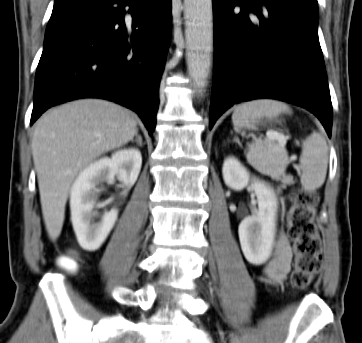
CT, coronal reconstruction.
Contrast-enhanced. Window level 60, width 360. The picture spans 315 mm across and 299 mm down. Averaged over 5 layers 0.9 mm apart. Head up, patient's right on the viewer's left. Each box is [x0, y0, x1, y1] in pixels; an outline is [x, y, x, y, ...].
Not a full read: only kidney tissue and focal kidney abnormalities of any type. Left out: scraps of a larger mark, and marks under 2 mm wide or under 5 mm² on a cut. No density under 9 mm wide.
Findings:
Right kidney tissue: outline [134, 147, 138, 148, 142, 157, 141, 170, 139, 175, 134, 184, 131, 186, 125, 186, 119, 179, 116, 178, 115, 178, 111, 183, 102, 184, 103, 189, 96, 201, 94, 208, 96, 216, 92, 220, 94, 222, 97, 222, 101, 219, 101, 214, 108, 212, 111, 208, 118, 210, 118, 218, 117, 222, 110, 231, 110, 234, 101, 248, 97, 251, 85, 251, 81, 248, 78, 243, 77, 236, 71, 221, 69, 198, 72, 191, 72, 186, 76, 181, 78, 175, 97, 159, 106, 156, 109, 158, 114, 152, 118, 150]. Left kidney tissue: outline [228, 157, 234, 157, 241, 163, 250, 172, 248, 176, 249, 177, 262, 178, 270, 183, 272, 186, 272, 190, 276, 193, 277, 200, 280, 203, 277, 207, 277, 232, 275, 235, 273, 249, 267, 260, 260, 265, 254, 265, 248, 262, 243, 254, 238, 234, 238, 229, 242, 220, 247, 215, 254, 214, 259, 210, 257, 205, 257, 197, 254, 194, 255, 188, 253, 187, 251, 182, 249, 181, 240, 191, 234, 191, 224, 182, 222, 167].
No focal abnormality is marked in the right kidney on this image.